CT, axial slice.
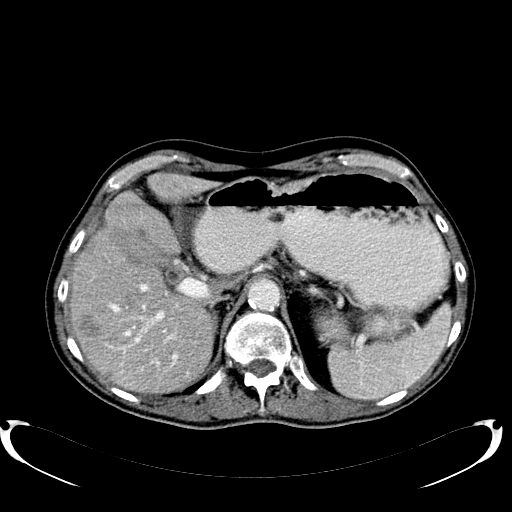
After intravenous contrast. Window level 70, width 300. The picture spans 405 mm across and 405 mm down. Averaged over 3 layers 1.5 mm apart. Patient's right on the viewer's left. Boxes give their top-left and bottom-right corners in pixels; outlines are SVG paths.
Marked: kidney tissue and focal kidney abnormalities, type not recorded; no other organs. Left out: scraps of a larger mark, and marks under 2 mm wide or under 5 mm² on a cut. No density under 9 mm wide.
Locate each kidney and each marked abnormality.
The slice lies above the level of the kidney, by less than 3 cm; no kidney tissue is cut.